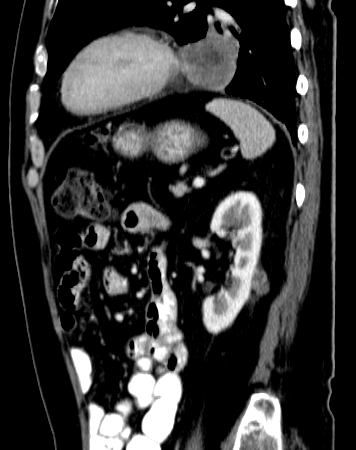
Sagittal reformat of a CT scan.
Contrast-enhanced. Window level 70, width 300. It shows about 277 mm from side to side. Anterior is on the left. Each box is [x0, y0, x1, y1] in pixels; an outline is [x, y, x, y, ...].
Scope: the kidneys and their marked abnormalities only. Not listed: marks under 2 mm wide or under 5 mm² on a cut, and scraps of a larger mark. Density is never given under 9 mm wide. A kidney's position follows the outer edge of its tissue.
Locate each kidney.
Left kidney tissue: outline [236, 191, 253, 192, 259, 201, 262, 214, 263, 231, 261, 235, 260, 256, 255, 270, 253, 272, 254, 273, 251, 283, 249, 297, 239, 314, 229, 327, 219, 333, 211, 333, 207, 329, 204, 322, 203, 302, 206, 297, 218, 295, 220, 290, 230, 283, 232, 268, 234, 265, 235, 248, 238, 246, 238, 236, 234, 228, 232, 226, 229, 226, 225, 237, 218, 237, 215, 232, 211, 231, 210, 223, 212, 216, 218, 205, 225, 197].
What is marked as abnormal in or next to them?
The left kidney has a focal abnormality of 25 x 15 mm, posterior interpolar region, outline [254, 270, 262, 270, 266, 272, 268, 291, 262, 298, 255, 301, 251, 301, 250, 300, 251, 295, 254, 291, 250, 284, 254, 277, 253, 275]; mean about 45 HU, hypodense to the adjacent parenchyma (185 HU).